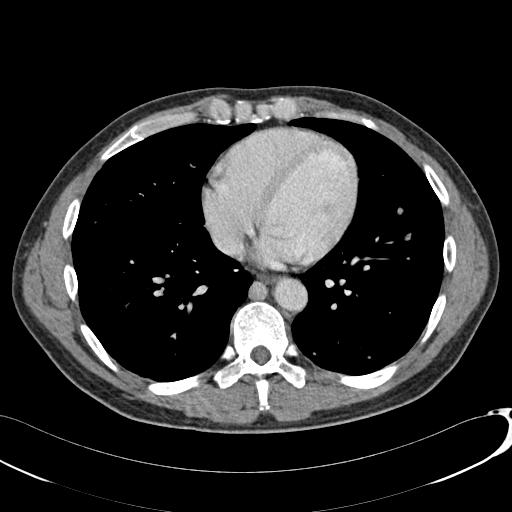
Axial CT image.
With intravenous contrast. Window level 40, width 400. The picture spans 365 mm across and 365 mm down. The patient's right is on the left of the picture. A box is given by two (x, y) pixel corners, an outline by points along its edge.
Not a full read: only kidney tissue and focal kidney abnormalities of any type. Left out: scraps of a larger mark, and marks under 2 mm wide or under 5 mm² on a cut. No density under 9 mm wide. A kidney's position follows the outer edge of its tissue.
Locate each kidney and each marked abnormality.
No kidney is on this slice, which lies about 10 cm above the level of the kidneys.